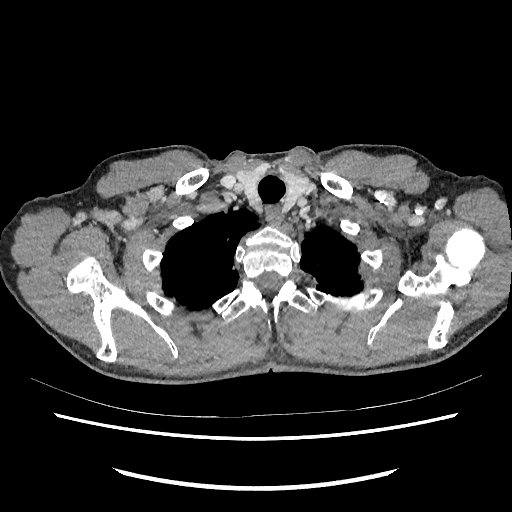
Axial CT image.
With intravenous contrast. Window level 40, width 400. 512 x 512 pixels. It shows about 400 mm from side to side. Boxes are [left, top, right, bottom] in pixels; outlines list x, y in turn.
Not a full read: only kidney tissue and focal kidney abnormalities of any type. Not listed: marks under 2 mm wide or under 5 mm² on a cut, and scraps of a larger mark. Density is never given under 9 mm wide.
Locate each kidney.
This slice is roughly 26 cm above the level of the kidneys and shows no kidney.
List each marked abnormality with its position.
None.